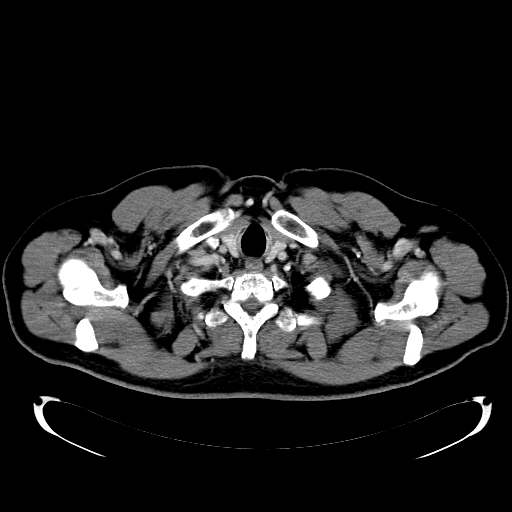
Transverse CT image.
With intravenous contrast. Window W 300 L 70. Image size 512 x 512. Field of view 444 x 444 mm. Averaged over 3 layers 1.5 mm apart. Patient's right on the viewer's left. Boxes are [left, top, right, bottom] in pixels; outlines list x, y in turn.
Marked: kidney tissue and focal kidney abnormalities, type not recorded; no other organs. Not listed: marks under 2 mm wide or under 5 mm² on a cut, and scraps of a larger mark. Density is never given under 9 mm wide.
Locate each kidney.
The slice lies above the level of the kidneys, by roughly 29 cm; no kidney tissue is cut.
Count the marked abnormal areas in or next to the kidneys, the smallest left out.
None.